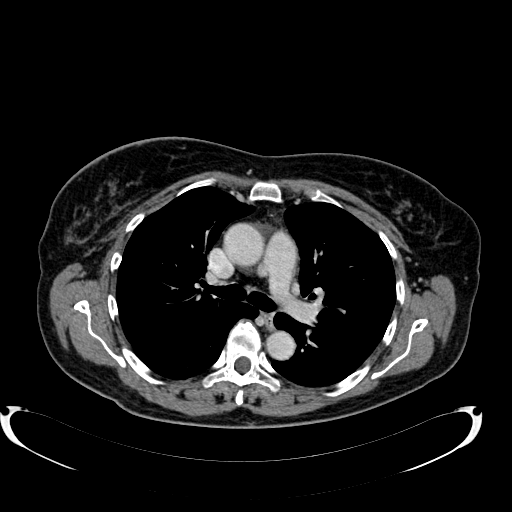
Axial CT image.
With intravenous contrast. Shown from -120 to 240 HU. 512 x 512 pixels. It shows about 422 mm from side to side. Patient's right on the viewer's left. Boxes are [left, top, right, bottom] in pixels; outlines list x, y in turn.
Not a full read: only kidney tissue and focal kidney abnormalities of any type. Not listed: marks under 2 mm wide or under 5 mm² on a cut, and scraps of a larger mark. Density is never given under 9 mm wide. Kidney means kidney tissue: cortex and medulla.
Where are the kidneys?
The slice lies above the level of the kidneys, by roughly 14 cm; no kidney tissue is cut.
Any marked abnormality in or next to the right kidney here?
No.
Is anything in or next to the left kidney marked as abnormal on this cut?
No.